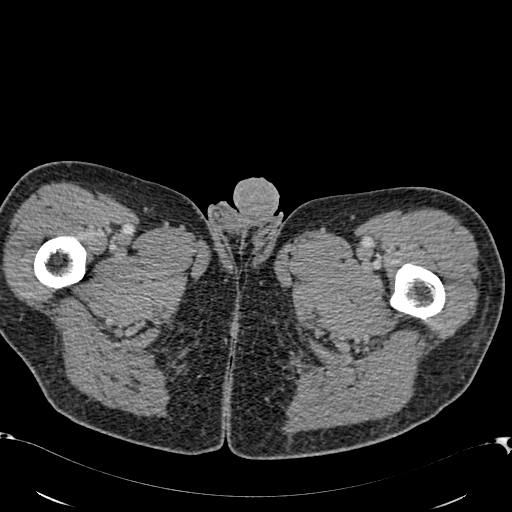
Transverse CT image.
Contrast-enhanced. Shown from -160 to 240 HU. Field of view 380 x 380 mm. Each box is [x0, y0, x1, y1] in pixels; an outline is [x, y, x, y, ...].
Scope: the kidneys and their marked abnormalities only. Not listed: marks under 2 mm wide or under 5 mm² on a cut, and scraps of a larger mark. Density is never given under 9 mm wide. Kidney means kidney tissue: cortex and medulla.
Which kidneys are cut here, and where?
No kidney is on this slice, which lies about 19 cm below the level of the kidneys.
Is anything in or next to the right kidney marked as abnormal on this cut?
No.
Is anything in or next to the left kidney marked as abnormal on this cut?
No.